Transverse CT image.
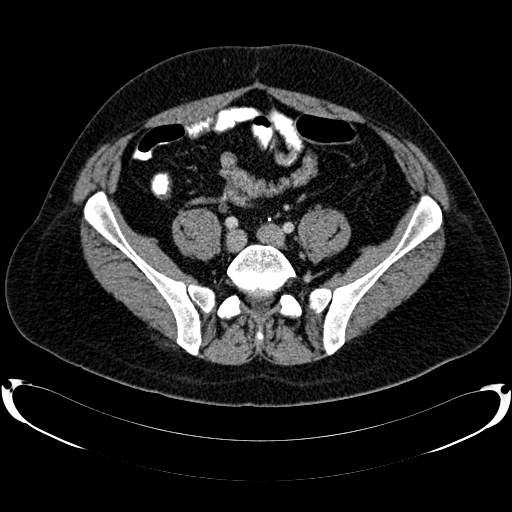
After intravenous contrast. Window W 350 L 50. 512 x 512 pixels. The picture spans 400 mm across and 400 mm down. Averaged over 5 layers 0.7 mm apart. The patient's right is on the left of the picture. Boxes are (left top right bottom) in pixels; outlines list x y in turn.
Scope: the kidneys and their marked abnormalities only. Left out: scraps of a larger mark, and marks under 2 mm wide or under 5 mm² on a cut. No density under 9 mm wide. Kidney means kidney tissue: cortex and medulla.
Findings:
No kidney is on this slice, which lies roughly 8 cm below the level of the kidneys.